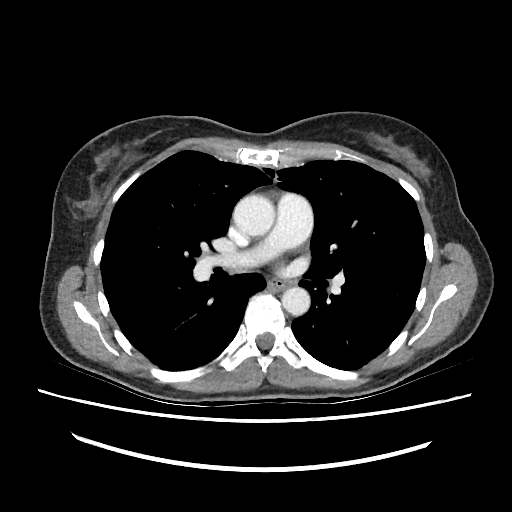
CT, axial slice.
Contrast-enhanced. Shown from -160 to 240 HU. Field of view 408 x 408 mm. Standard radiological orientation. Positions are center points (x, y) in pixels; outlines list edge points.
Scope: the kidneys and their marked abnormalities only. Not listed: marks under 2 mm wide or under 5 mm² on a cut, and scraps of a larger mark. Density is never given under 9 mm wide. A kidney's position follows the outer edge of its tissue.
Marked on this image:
No kidney is on this slice, which lies roughly 13 cm above the level of the kidneys.